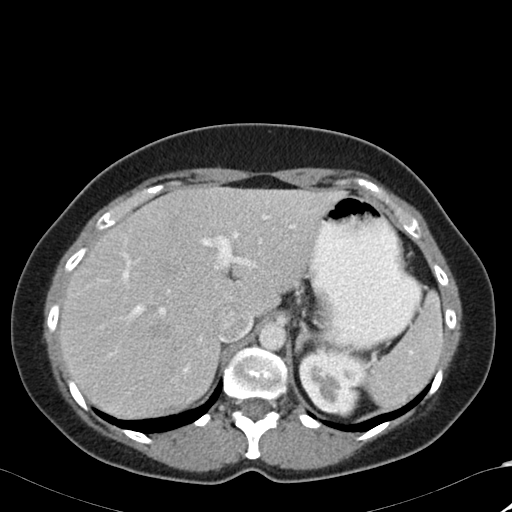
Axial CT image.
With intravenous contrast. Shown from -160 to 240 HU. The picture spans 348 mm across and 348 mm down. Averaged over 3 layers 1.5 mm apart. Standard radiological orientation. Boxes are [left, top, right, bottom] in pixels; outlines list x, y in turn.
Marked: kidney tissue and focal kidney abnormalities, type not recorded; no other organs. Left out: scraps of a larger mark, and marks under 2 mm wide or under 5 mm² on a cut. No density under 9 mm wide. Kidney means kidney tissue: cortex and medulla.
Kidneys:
No right kidney on this image. Left kidney [298, 350, 366, 417]; the slice crosses its upper third.
No focal abnormality is recorded in the left kidney on this cut.